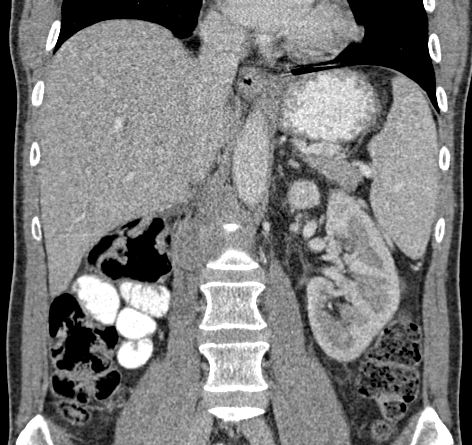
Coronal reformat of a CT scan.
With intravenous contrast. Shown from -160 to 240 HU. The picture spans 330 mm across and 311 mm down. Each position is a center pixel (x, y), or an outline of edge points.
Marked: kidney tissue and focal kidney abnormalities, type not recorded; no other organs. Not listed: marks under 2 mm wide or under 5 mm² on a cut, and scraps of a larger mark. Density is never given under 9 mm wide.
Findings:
No right kidney on this image. Left kidney tissue: in two parts, outline (298, 181) (310, 181) (317, 186) (318, 192) (320, 194) (320, 203) (318, 205) (313, 208) (310, 208) (308, 210) (292, 210) (288, 204) (289, 186) and outline (335, 191) (341, 191) (355, 198) (357, 202) (365, 210) (365, 212) (370, 216) (372, 223) (390, 249) (392, 259) (394, 261) (398, 276) (400, 278) (401, 287) (400, 304) (391, 320) (385, 326) (381, 333) (372, 340) (364, 353) (360, 357) (348, 364) (340, 363) (334, 360) (322, 350) (322, 348) (315, 340) (315, 336) (311, 328) (310, 319) (308, 317) (307, 285) (313, 278) (324, 277) (334, 284) (334, 297) (332, 299) (332, 305) (325, 309) (336, 320) (341, 320) (348, 313) (346, 310) (341, 310) (341, 306) (348, 302) (347, 297) (351, 290) (351, 284) (357, 281) (355, 280) (355, 276) (348, 270) (345, 257) (340, 254) (328, 253) (327, 249) (330, 244) (326, 238) (327, 233) (325, 231) (325, 226) (327, 224) (327, 208) (328, 201) (332, 193).
No lesion is recorded in the left kidney on this cut.